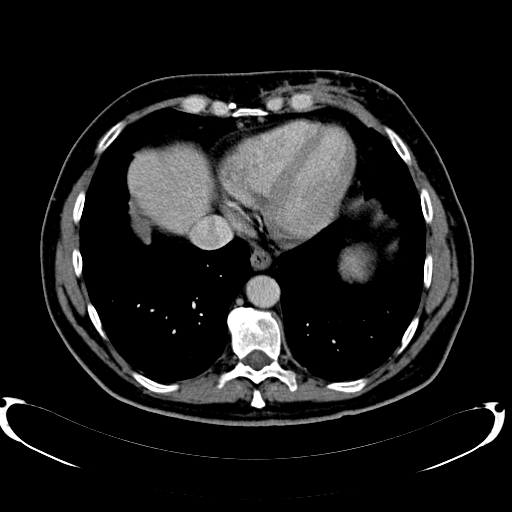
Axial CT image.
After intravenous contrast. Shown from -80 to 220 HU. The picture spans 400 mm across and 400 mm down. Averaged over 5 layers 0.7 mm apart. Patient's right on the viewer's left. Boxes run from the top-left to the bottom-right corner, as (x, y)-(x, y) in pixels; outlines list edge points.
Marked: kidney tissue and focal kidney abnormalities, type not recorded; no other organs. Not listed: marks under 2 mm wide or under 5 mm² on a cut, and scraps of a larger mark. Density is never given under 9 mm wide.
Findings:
This slice is roughly 5 cm above the level of the kidneys and shows no kidney.